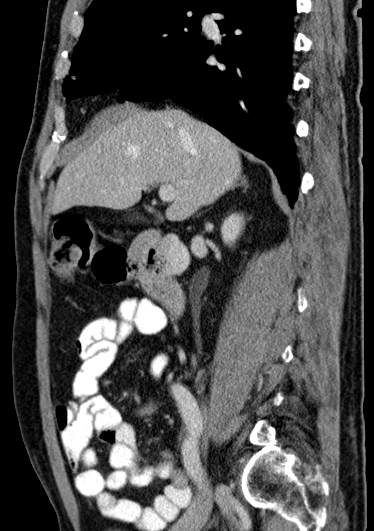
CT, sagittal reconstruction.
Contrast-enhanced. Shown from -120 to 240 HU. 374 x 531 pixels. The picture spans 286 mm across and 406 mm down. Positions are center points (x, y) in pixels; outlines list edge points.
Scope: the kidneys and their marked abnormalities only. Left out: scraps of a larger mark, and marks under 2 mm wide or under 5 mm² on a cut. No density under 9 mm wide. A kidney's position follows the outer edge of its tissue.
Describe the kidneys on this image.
Right kidney tissue: outline (234, 213) (242, 214) (244, 217) (244, 226) (242, 230) (242, 233) (237, 242) (234, 245) (228, 245) (224, 242) (222, 237) (222, 225) (226, 218).
No focal abnormality is recorded in the right kidney on this cut.